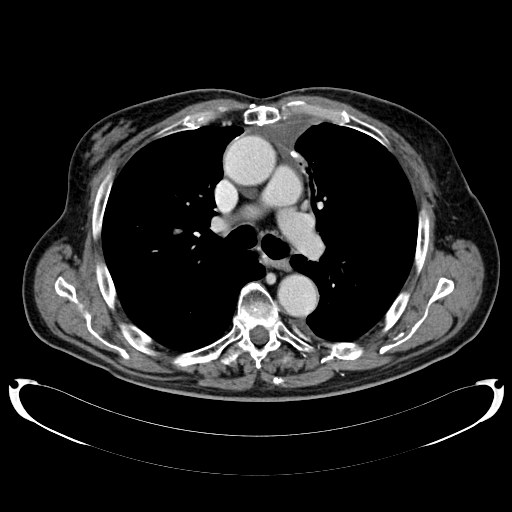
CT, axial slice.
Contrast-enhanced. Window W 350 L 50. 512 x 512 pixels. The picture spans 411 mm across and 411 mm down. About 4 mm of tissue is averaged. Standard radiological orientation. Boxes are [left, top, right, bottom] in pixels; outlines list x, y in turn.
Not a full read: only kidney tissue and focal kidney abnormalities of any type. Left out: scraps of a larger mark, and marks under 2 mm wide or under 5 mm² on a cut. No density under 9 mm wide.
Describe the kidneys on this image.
This slice is roughly 17 cm above the level of the kidneys and shows no kidney.